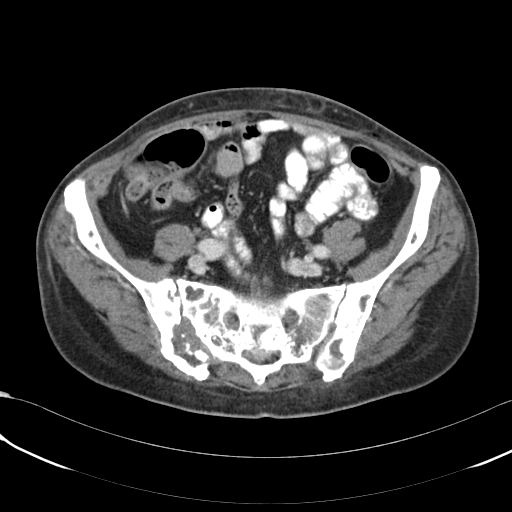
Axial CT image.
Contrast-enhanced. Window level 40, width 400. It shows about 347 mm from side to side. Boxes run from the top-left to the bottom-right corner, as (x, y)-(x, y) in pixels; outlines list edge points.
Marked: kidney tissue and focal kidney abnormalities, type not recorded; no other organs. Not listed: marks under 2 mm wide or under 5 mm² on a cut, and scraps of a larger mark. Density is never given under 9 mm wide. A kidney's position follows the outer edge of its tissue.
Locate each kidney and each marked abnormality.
The slice lies below the level of the kidneys, by roughly 6 cm; no kidney tissue is cut.